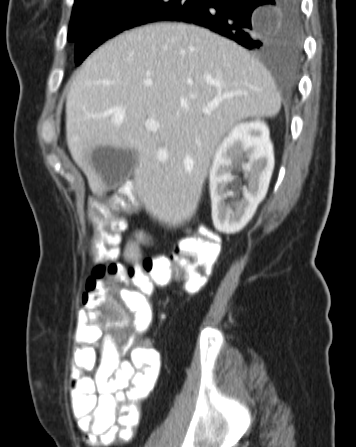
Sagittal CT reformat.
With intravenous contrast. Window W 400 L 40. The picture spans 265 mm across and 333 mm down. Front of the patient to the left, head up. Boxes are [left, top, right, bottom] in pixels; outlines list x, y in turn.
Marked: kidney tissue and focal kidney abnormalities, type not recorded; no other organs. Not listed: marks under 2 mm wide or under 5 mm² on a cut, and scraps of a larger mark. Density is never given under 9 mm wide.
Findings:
Right kidney tissue: [207, 119, 277, 236].
No focal lesion is recorded in the right kidney on this cut.